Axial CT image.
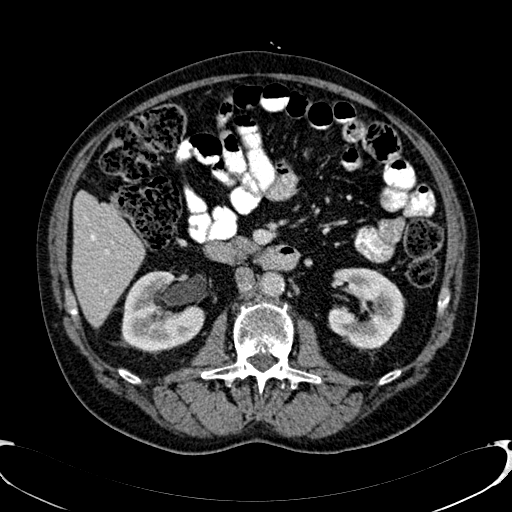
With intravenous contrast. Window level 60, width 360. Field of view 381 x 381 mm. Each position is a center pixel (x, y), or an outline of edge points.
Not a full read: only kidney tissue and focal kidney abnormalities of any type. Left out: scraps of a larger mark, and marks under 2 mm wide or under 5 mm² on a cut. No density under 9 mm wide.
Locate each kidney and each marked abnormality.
Right kidney tissue: outline (153, 271) (167, 271) (168, 273) (172, 273) (173, 277) (175, 278) (171, 284) (166, 285) (164, 288) (158, 290) (155, 295) (155, 303) (157, 306) (155, 313) (156, 317) (160, 317) (164, 320) (166, 320) (167, 318) (174, 317) (177, 314) (182, 313) (189, 306) (198, 306) (203, 310) (204, 313) (202, 328) (191, 340) (189, 340) (187, 343) (177, 345) (176, 347) (166, 349) (165, 351) (157, 352) (144, 351) (143, 349) (134, 347) (133, 345) (126, 343) (124, 337) (122, 336) (121, 330) (122, 321) (124, 320) (126, 297) (128, 296) (130, 289) (141, 277) (143, 277) (146, 274) (152, 273); the slice crosses its mid portion. Left kidney tissue: outline (341, 269) (370, 269) (378, 271) (379, 273) (384, 275) (388, 280) (390, 280) (402, 293) (404, 301) (404, 313) (402, 323) (400, 324) (399, 328) (392, 334) (390, 340) (382, 347) (374, 349) (356, 347) (350, 341) (336, 333) (329, 327) (328, 312) (335, 305) (347, 309) (360, 321) (365, 321) (372, 309) (372, 303) (370, 301) (361, 301) (358, 297) (352, 294) (346, 282) (338, 278) (333, 278) (335, 271); the slice crosses its mid portion.
No focal abnormality is marked in either kidney on this image.